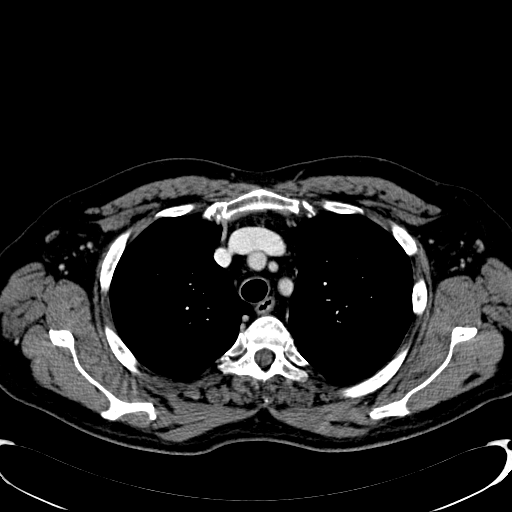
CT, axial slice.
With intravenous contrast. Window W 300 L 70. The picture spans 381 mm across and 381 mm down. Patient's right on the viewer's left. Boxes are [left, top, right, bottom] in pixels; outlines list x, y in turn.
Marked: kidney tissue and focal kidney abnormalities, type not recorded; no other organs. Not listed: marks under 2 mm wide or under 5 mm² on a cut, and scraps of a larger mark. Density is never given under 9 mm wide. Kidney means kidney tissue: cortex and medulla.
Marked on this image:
The slice lies above the level of the kidneys, by about 24 cm; no kidney tissue is cut.